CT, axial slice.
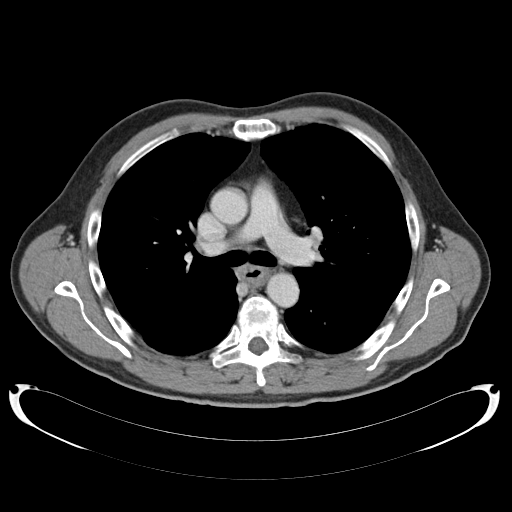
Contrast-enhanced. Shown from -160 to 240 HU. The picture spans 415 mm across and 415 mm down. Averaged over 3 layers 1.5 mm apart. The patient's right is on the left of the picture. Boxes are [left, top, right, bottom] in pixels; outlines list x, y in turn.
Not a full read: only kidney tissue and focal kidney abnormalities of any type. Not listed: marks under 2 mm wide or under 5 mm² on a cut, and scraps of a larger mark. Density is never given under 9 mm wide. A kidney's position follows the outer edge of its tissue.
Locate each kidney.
No kidney is on this slice, which lies about 15 cm above the level of the kidneys.
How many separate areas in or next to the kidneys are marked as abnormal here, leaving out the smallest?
None.